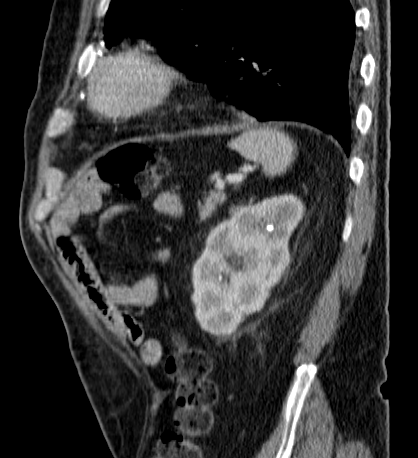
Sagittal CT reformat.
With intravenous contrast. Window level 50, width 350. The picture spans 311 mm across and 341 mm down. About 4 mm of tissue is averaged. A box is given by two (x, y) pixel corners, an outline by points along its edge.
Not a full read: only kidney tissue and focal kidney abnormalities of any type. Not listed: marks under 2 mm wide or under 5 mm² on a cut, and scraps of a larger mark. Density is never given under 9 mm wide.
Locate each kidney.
Left kidney (190, 192)-(306, 337).
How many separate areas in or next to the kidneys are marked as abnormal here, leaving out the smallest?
None to list on this cut.